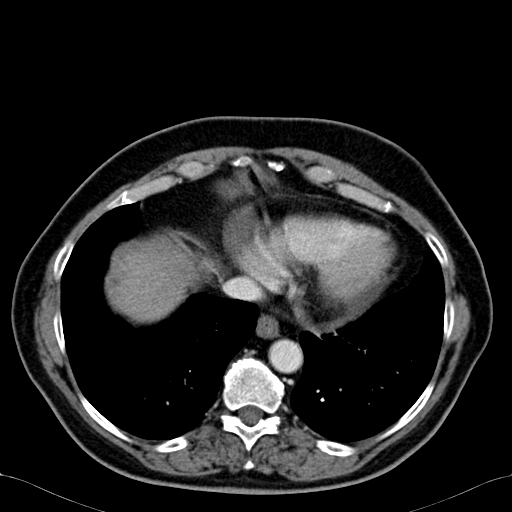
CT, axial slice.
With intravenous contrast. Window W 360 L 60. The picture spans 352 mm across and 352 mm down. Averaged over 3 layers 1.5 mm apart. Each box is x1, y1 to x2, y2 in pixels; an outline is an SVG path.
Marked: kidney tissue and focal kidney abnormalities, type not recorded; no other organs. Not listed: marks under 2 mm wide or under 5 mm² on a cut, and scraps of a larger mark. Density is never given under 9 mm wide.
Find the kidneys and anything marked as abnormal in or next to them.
No kidney is on this slice, which lies roughly 7 cm above the level of the kidney.